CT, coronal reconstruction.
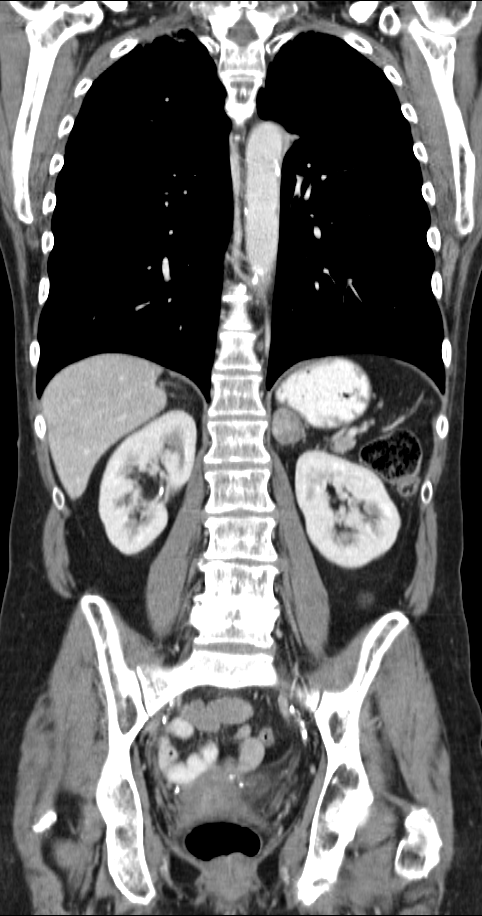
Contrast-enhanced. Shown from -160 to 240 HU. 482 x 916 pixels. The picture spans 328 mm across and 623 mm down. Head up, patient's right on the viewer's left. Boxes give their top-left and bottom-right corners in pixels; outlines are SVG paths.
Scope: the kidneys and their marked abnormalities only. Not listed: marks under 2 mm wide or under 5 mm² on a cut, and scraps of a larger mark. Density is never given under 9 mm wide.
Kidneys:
Right kidney tissue: x1=97 y1=408 x2=199 y2=557. The left renal parenchyma is at x1=293 y1=449 x2=403 y2=570.
No focal abnormality is marked in either kidney on this image.